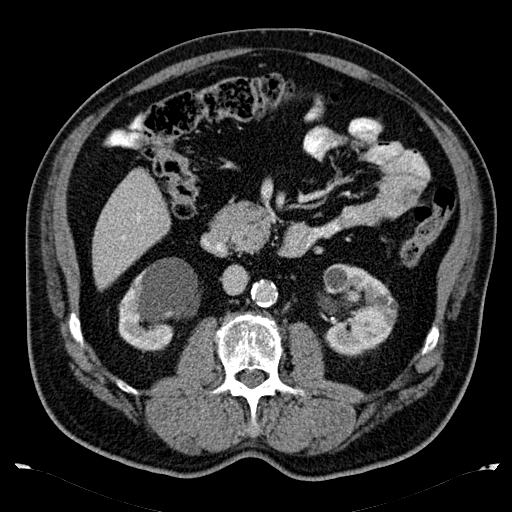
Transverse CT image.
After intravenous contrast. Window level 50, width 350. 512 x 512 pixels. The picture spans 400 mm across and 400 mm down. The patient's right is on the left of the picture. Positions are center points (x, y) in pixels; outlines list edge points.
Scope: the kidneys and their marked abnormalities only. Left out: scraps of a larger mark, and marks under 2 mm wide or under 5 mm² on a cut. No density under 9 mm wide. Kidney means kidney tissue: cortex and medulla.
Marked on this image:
Right kidney tissue: outline (142, 273) (143, 275) (141, 283) (141, 291) (139, 295) (137, 309) (138, 313) (145, 321) (140, 321) (138, 323) (143, 328) (148, 330) (154, 329) (156, 327) (172, 328) (172, 337) (169, 343) (159, 351) (143, 351) (142, 349) (133, 346) (132, 344) (127, 342) (121, 335) (119, 335) (118, 320) (120, 317) (120, 303) (122, 302) (125, 294) (130, 288) (134, 290) (138, 288) (137, 284) (134, 280). Left kidney tissue: outline (335, 264) (343, 264) (345, 266) (362, 270) (377, 279) (387, 288) (393, 301) (388, 304) (388, 298) (381, 294) (375, 298) (375, 304) (379, 306) (388, 305) (388, 307) (393, 310) (398, 309) (398, 317) (395, 317) (392, 312) (387, 313) (384, 317) (384, 320) (386, 323) (390, 326) (393, 326) (387, 339) (376, 347) (363, 351) (362, 350) (360, 354) (341, 353) (332, 348) (325, 339) (326, 332) (334, 327) (334, 325) (345, 324) (345, 327) (352, 327) (354, 325) (356, 318) (361, 314) (367, 305) (367, 300) (363, 293) (347, 289) (340, 290) (346, 282) (347, 274) (342, 267) (334, 267), cut through its mid portion.
6 by 5 mm focal abnormality of the right kidney, anterior part, at center (134, 286).
The right kidney has a focal abnormality of 56 by 44 mm, anteromedial part, outline (171, 257) (185, 260) (191, 266) (193, 271) (197, 274) (197, 292) (190, 305) (186, 309) (179, 312) (170, 312) (167, 314) (167, 317) (163, 322) (152, 323) (142, 318) (138, 314) (137, 310) (139, 294) (141, 290) (142, 276) (147, 268) (152, 265) (155, 261); about 10 HU inside, near water density.
The left kidney has a focal abnormality of 20 by 17 mm, anteromedial part, at center (336, 278); average density 5 HU, close to water in density.
Focal abnormality of the left kidney, 6 by 5 mm, at center (367, 324).
Focal abnormality of the left kidney, at center (381, 300); only its edge is cut here.
Focal abnormality of the left kidney, 11 by 10 mm, at center (390, 319); attenuation near 50 HU, lower than the kidney tissue beside it (about 110 HU).
Focal abnormality of the left kidney, 8 by 7 mm, at center (393, 305).